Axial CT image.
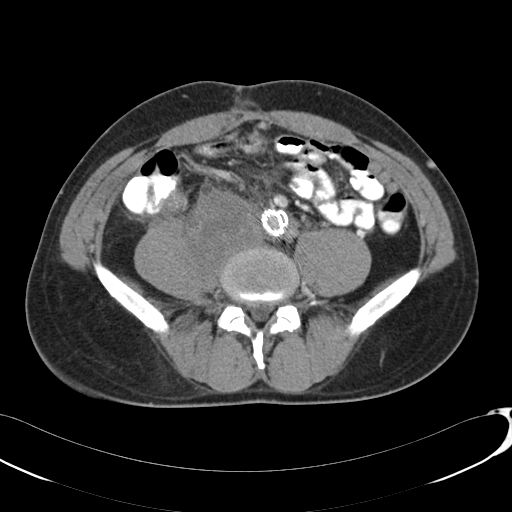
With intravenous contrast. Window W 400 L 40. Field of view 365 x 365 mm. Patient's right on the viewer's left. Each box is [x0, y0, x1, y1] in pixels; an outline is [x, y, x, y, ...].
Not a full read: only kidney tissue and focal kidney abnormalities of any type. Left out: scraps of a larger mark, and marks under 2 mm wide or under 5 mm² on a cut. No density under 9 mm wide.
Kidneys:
The slice lies below the level of the kidneys, by roughly 4 cm; no kidney tissue is cut.